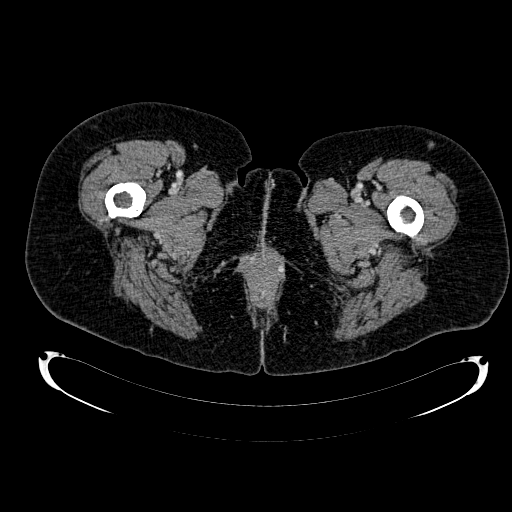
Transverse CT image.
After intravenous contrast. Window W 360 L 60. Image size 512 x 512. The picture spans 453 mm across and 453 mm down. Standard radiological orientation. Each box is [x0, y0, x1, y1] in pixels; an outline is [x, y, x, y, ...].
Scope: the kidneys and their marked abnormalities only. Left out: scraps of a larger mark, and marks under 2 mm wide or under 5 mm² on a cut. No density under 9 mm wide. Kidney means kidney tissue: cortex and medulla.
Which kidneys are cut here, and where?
The slice lies below the level of the kidneys, by roughly 23 cm; no kidney tissue is cut.
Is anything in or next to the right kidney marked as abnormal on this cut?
No.
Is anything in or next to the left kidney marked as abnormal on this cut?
No.